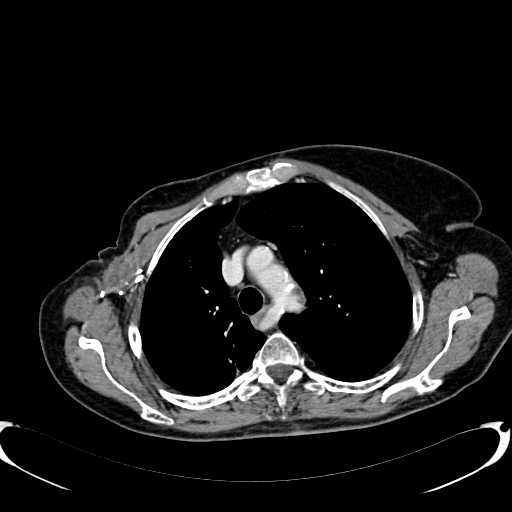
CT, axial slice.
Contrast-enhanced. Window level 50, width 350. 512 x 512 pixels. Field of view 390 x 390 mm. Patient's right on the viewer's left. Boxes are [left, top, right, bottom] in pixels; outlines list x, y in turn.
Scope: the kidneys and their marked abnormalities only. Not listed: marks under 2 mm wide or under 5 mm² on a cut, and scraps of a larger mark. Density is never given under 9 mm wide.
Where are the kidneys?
The slice lies above the level of the kidney, by roughly 21 cm; no kidney tissue is cut.
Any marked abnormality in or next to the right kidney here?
No.
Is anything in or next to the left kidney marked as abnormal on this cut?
No.